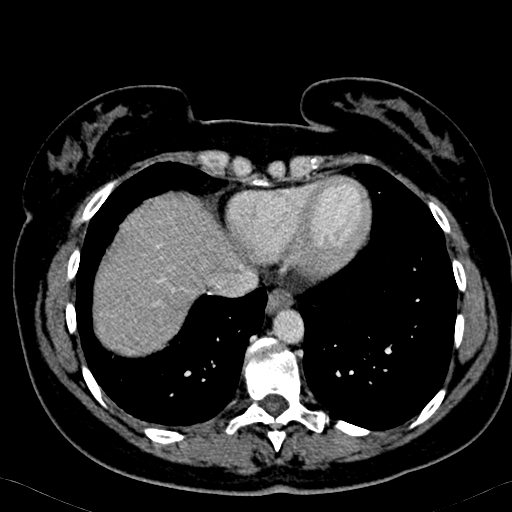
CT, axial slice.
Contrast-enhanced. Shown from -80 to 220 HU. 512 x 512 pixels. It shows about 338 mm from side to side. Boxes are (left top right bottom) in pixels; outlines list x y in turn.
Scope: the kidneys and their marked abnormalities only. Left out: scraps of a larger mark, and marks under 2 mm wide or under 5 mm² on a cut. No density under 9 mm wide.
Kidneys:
No kidney is on this slice, which lies roughly 4 cm above the level of the kidneys.